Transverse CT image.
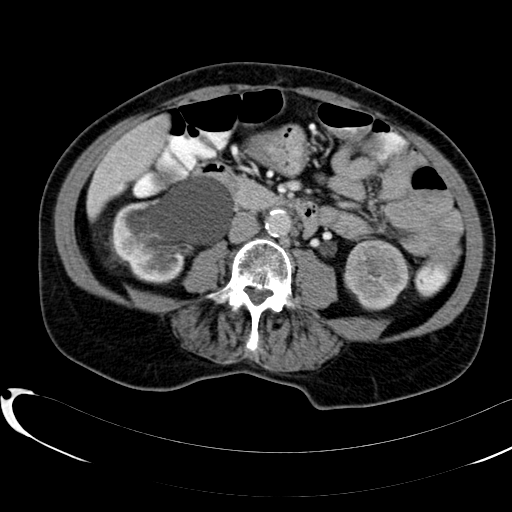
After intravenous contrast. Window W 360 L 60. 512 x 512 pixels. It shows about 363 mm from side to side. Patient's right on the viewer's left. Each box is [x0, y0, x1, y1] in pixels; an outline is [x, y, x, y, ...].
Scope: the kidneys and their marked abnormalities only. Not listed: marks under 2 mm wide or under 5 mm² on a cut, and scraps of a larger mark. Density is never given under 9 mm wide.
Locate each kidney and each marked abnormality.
Right kidney [111, 200, 186, 284]. The left renal parenchyma is at [342, 238, 411, 312], cut through its lower pole.
No focal abnormality is marked in the left kidney on this image.